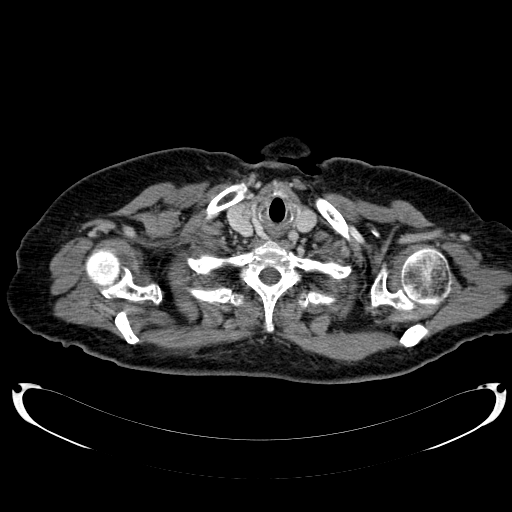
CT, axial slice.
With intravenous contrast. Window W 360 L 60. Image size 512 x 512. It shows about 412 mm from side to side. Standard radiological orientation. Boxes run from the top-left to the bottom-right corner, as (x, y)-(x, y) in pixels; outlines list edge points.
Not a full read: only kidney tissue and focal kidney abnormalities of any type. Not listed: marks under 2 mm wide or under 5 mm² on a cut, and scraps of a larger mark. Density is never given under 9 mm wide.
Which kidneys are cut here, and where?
No kidney is on this slice, which lies roughly 24 cm above the level of the kidneys.
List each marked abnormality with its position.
None.